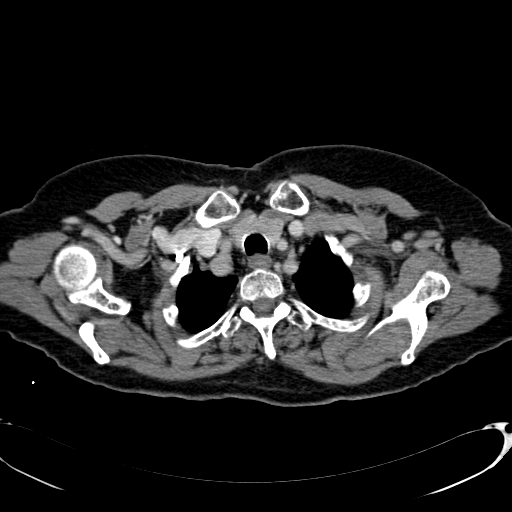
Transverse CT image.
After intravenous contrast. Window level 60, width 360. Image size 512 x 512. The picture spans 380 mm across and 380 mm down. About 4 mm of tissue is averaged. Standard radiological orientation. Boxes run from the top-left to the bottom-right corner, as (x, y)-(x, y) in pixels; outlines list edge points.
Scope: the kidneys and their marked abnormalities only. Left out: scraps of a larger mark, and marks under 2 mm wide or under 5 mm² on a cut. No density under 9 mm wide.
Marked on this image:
No kidney is on this slice, which lies about 24 cm above the level of the kidneys.